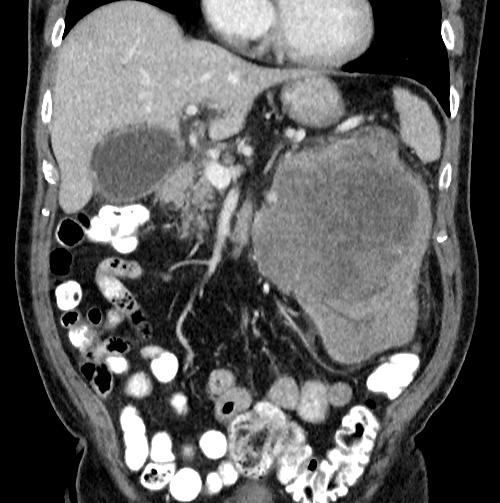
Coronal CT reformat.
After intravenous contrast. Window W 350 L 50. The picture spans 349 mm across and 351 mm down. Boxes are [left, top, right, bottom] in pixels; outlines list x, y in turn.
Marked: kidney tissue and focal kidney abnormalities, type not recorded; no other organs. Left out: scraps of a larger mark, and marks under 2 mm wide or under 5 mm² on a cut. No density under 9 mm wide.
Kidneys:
The right kidney is not seen on this cut. On the left, this cut meets only the focal abnormality; it joins the kidney tissue on other slices.
- Focal abnormality of the left kidney, 165 x 123 mm, outline [380, 130, 387, 131, 394, 136, 397, 141, 398, 153, 396, 154, 421, 179, 425, 198, 431, 204, 428, 212, 430, 216, 428, 238, 417, 287, 417, 314, 414, 327, 414, 335, 405, 344, 387, 348, 374, 353, 366, 360, 356, 363, 341, 363, 338, 362, 322, 345, 317, 327, 299, 302, 280, 290, 278, 285, 272, 281, 270, 277, 260, 268, 258, 252, 256, 244, 252, 238, 252, 233, 253, 228, 255, 226, 255, 222, 260, 218, 262, 213, 272, 181, 277, 170, 281, 165, 299, 153, 322, 146, 330, 140, 337, 140, 351, 136, 367, 136]; mean about 55 HU.